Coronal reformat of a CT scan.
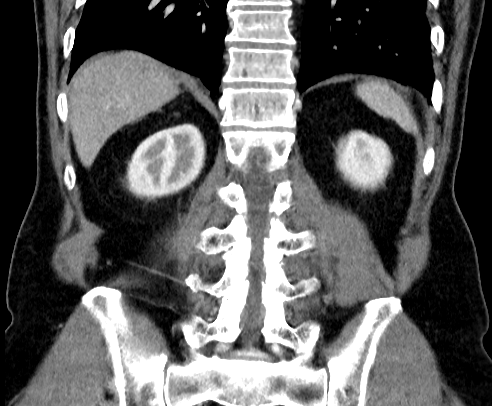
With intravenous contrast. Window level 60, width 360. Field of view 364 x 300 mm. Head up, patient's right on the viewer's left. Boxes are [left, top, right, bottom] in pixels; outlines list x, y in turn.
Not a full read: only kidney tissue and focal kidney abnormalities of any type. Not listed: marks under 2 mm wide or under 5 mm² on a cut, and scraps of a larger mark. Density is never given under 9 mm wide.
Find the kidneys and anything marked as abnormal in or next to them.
The right renal parenchyma is at [125, 122, 207, 201]. The left renal parenchyma is at [334, 128, 394, 191].
No lesion is recorded in either kidney on this cut.